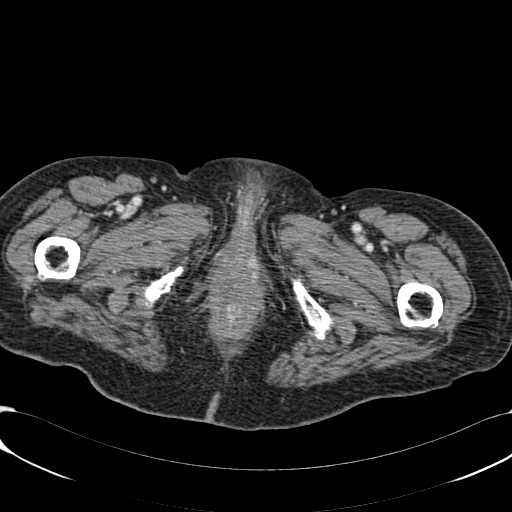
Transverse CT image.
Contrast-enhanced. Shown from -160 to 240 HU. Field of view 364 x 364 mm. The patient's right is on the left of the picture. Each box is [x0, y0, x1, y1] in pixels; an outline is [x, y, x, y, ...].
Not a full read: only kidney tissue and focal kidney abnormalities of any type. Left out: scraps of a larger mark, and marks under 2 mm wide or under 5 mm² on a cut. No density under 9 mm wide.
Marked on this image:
No kidney is on this slice, which lies roughly 21 cm below the level of the kidneys.